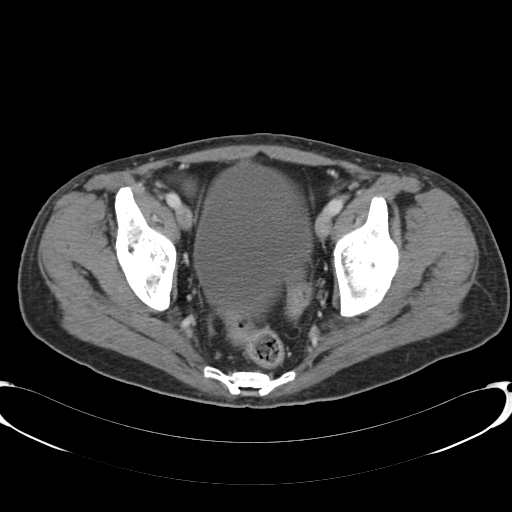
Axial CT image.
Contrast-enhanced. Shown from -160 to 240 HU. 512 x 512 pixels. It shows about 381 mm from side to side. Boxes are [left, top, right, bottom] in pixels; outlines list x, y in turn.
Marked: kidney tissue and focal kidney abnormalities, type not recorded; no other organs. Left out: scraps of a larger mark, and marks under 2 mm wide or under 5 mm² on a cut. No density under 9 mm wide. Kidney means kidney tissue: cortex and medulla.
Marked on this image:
This slice is about 15 cm below the level of the kidneys and shows no kidney.